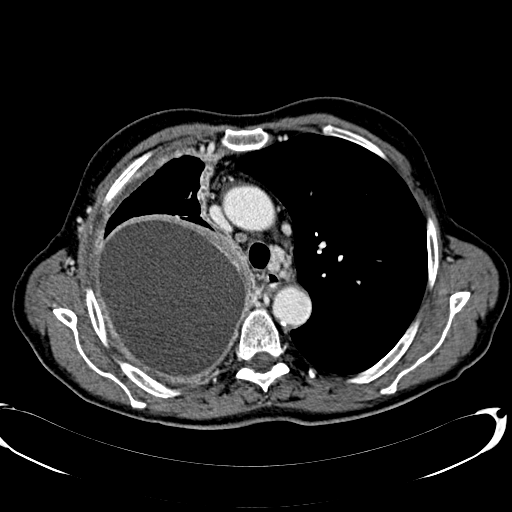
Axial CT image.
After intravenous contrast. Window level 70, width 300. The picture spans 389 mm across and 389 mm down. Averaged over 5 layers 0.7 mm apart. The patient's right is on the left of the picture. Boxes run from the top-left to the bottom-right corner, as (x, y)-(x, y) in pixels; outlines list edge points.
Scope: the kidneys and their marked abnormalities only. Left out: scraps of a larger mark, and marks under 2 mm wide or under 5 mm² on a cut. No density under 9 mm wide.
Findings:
No kidney is on this slice, which lies about 19 cm above the level of the kidney.